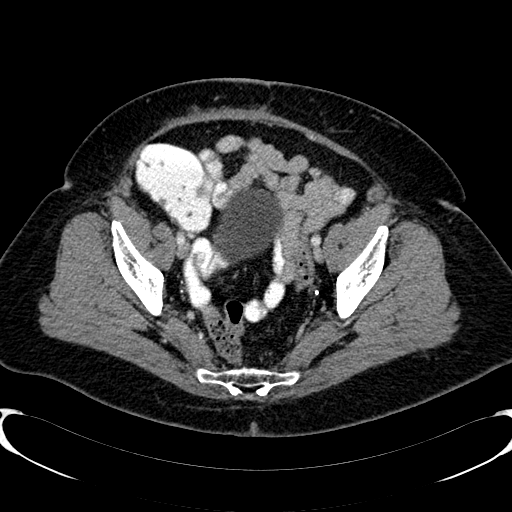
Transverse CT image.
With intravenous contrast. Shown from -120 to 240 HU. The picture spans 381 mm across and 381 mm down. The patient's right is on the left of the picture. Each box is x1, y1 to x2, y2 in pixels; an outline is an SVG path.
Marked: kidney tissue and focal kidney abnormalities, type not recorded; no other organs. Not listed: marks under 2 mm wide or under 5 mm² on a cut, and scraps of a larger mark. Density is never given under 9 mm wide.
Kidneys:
No kidney is on this slice, which lies about 11 cm below the level of the kidneys.